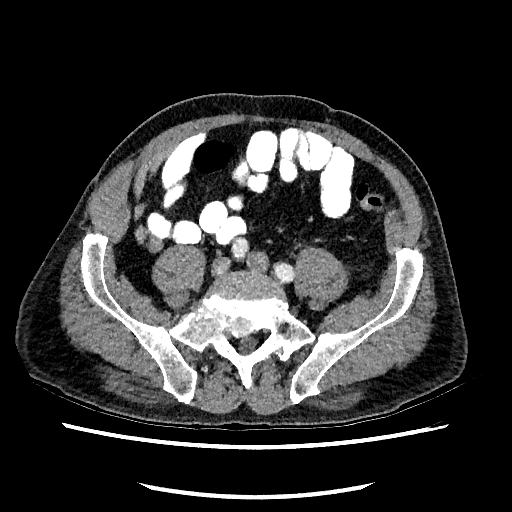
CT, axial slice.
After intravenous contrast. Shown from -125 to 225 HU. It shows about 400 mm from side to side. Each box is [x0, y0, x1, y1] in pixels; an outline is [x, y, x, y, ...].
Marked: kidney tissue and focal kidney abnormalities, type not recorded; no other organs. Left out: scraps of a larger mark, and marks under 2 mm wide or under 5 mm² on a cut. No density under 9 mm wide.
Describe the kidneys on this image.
The slice lies below the level of the kidneys, by roughly 7 cm; no kidney tissue is cut.